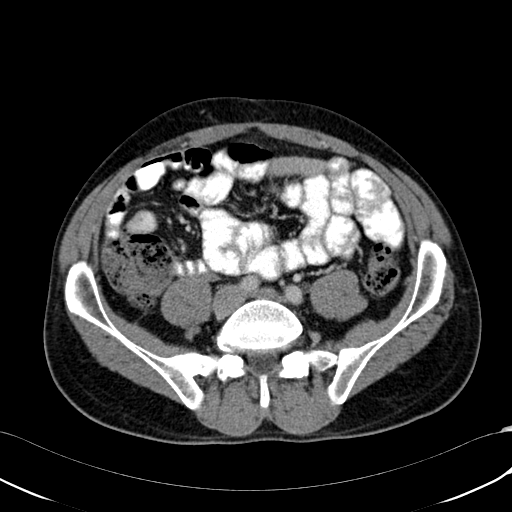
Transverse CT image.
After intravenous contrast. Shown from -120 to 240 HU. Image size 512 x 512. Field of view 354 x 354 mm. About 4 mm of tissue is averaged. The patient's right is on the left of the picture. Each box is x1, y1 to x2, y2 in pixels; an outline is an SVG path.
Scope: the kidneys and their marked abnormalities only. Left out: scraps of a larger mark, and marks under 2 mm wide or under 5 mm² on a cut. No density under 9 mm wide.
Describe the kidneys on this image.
This slice is roughly 5 cm below the level of the kidneys and shows no kidney.